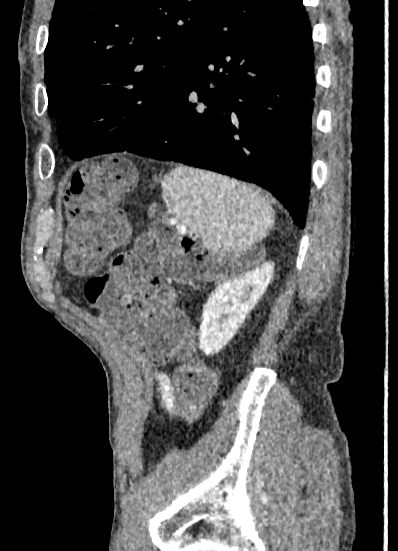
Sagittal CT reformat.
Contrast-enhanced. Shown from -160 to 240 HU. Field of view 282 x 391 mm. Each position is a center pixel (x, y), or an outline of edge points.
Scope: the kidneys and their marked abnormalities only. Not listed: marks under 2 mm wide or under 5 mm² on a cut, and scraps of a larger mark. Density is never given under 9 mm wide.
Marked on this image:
Left kidney tissue: outline (261, 263) (271, 263) (272, 271) (270, 275) (270, 280) (267, 283) (266, 288) (261, 297) (227, 345) (217, 352) (206, 352) (203, 349) (200, 341) (200, 327) (202, 324) (204, 307) (207, 302) (216, 290) (218, 290) (228, 282) (242, 276).
No focal abnormality is recorded in the left kidney on this cut.